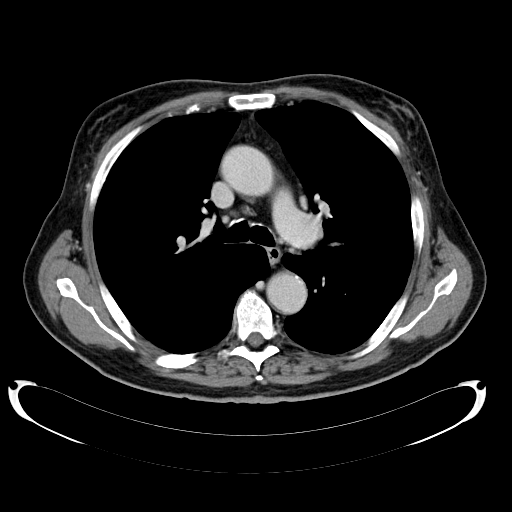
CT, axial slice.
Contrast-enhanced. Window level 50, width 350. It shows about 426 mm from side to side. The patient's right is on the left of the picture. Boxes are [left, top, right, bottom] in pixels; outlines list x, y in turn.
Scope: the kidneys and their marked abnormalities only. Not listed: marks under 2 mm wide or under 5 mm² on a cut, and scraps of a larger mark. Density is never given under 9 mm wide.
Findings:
No kidney is on this slice, which lies about 16 cm above the level of the kidneys.